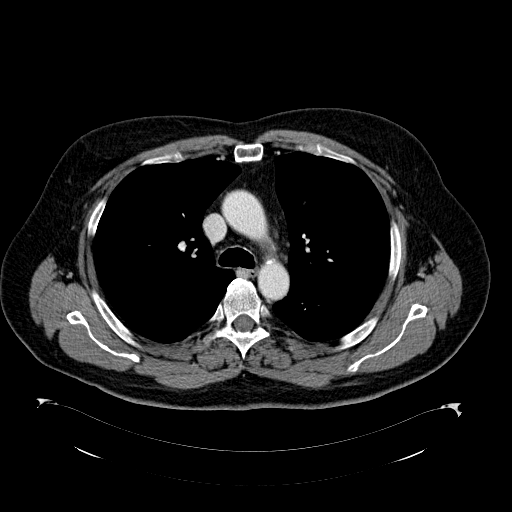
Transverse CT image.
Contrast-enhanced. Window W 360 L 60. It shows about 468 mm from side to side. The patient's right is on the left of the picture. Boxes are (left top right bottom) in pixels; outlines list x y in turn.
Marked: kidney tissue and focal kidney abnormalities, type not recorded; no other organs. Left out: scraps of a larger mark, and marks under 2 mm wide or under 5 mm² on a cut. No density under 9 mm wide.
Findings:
The slice lies above the level of the kidneys, by roughly 18 cm; no kidney tissue is cut.